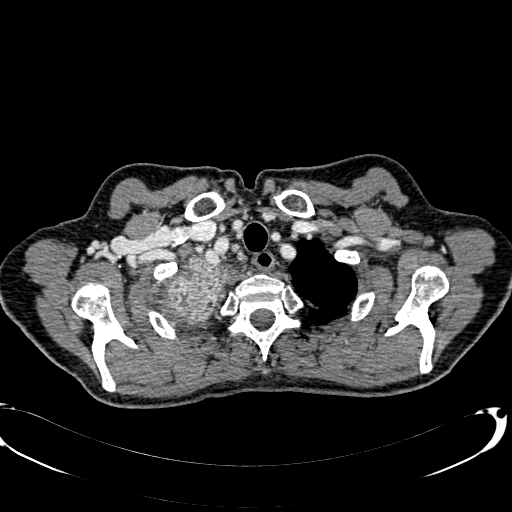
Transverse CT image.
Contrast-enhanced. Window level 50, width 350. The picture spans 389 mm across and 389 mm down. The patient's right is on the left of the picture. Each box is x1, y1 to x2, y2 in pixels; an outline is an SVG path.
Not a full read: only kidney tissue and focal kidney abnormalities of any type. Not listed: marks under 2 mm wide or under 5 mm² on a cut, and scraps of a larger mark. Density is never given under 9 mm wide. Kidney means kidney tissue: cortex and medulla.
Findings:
The slice lies above the level of the kidney, by about 26 cm; no kidney tissue is cut.